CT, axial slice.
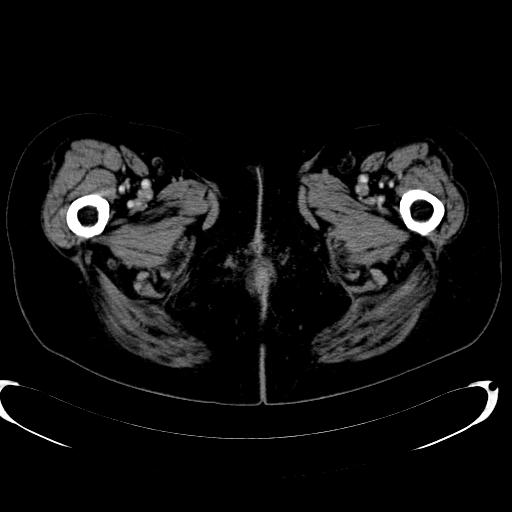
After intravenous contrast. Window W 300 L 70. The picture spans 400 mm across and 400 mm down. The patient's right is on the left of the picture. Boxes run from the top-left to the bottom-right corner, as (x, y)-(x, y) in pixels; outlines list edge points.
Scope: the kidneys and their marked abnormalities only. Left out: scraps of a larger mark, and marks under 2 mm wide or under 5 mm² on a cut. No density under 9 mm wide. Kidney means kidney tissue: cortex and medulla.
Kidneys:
No kidney is on this slice, which lies about 21 cm below the level of the kidneys.